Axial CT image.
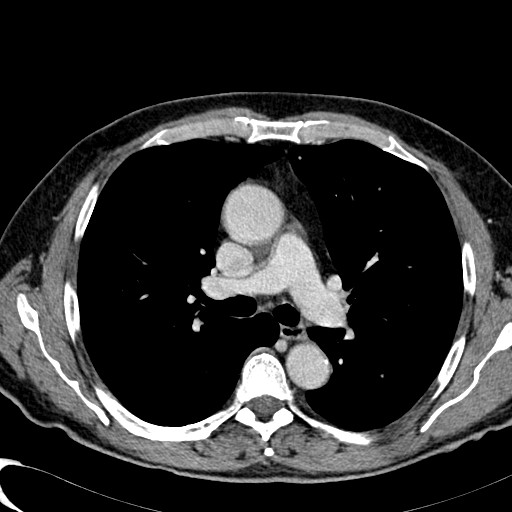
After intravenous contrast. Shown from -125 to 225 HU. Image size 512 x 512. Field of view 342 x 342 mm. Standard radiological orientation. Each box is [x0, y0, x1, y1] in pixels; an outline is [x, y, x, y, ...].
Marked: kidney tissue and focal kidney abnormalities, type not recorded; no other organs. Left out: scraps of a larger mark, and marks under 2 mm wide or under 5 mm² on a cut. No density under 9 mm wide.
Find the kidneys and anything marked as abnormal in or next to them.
No kidney is on this slice, which lies roughly 16 cm above the level of the kidneys.